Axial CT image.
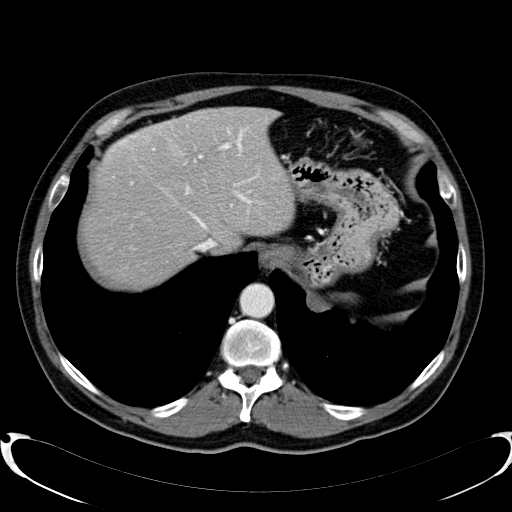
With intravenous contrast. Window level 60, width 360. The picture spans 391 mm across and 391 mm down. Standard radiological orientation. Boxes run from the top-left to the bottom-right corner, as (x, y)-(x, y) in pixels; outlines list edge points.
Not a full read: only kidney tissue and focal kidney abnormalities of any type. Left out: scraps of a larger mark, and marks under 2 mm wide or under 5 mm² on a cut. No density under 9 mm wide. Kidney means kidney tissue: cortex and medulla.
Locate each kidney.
The slice lies above the level of the kidney, by roughly 6 cm; no kidney tissue is cut.
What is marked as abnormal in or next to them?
None.